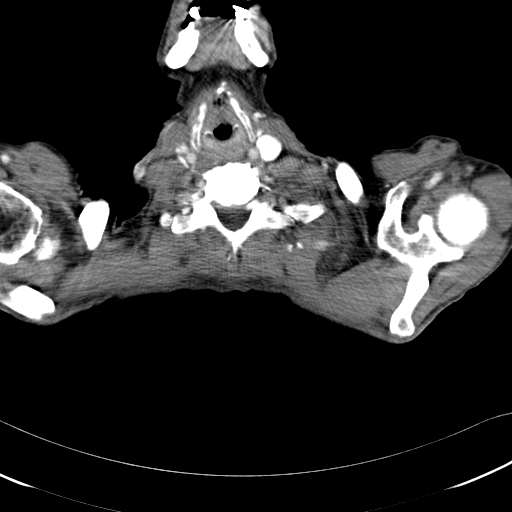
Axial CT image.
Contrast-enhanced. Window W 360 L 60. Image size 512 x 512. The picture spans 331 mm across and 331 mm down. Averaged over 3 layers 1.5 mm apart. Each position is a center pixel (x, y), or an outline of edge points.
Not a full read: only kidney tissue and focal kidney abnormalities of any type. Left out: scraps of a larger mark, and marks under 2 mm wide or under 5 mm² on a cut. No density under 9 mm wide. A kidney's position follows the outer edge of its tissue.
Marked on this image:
The slice lies above the level of the kidneys, by roughly 24 cm; no kidney tissue is cut.